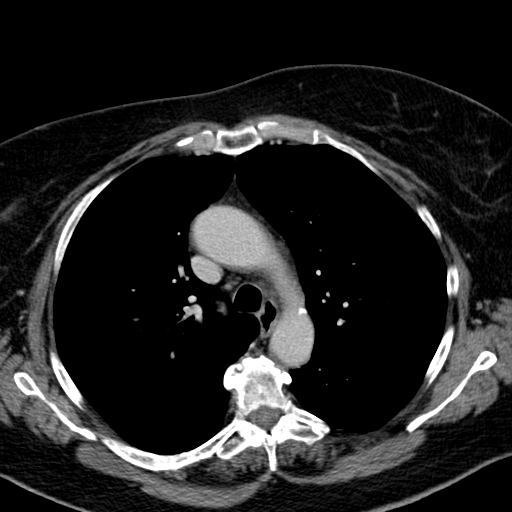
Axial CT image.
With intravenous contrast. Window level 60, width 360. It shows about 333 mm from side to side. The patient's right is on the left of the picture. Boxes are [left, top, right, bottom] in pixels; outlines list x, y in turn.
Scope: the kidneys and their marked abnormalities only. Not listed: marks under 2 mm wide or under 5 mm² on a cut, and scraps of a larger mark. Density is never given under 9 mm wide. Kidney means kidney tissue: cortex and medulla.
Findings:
The slice lies above the level of the kidneys, by roughly 17 cm; no kidney tissue is cut.